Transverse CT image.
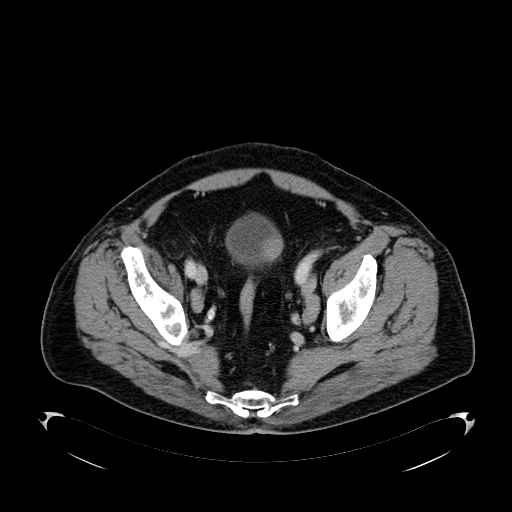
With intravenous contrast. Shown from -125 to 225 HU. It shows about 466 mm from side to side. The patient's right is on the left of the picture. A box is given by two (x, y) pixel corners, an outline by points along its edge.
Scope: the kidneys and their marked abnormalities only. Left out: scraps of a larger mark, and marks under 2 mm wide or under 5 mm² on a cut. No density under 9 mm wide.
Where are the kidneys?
No kidney is on this slice, which lies about 15 cm below the level of the kidneys.
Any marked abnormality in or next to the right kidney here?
No.
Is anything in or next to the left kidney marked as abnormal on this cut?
No.